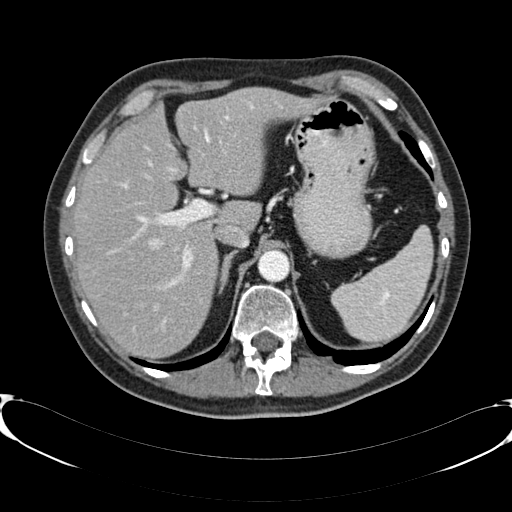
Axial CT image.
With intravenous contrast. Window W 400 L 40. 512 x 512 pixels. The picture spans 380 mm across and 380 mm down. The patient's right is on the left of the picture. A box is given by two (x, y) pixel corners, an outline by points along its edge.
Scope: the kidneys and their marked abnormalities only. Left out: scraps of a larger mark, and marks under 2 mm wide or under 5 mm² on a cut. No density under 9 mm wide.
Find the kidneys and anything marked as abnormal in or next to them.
The slice lies above the level of the kidneys, by less than 3 cm; no kidney tissue is cut.